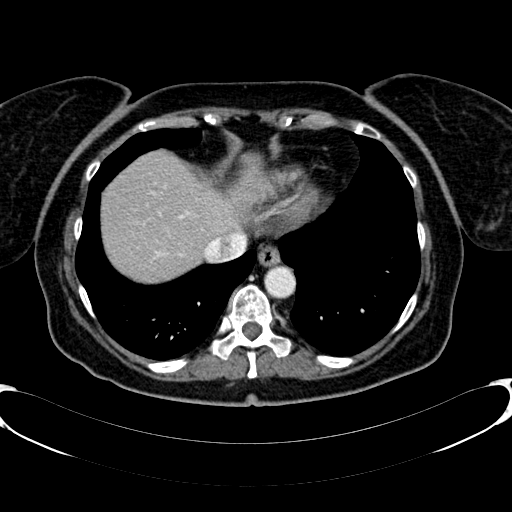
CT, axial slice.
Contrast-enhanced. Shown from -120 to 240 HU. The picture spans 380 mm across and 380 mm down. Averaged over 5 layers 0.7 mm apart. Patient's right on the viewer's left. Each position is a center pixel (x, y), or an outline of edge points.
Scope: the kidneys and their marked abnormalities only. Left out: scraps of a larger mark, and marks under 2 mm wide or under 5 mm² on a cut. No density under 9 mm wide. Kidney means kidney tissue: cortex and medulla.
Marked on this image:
No kidney is on this slice, which lies about 7 cm above the level of the kidney.